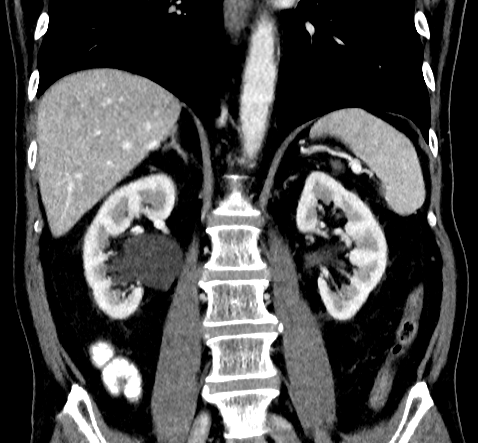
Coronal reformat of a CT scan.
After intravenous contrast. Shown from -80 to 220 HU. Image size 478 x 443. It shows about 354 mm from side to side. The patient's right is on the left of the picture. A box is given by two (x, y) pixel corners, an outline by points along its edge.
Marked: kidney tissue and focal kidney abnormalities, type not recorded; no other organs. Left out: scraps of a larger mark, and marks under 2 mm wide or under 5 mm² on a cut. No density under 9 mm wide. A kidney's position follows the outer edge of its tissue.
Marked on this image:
The right renal parenchyma is at (82, 173)-(177, 322). Left kidney tissue: (294, 169)-(389, 323).
No focal abnormality is recorded in either kidney on this cut.